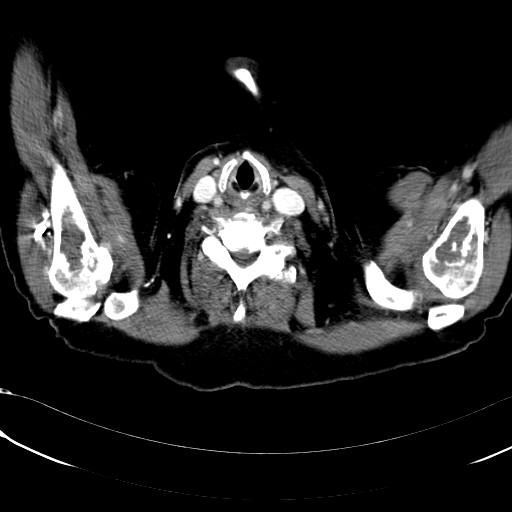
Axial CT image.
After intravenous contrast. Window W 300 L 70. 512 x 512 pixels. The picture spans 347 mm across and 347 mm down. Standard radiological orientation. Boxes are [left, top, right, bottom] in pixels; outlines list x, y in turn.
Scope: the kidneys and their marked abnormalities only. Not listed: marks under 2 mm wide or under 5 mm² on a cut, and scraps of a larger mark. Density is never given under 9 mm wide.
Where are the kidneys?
The slice lies above the level of the kidneys, by about 25 cm; no kidney tissue is cut.
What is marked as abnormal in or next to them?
None.